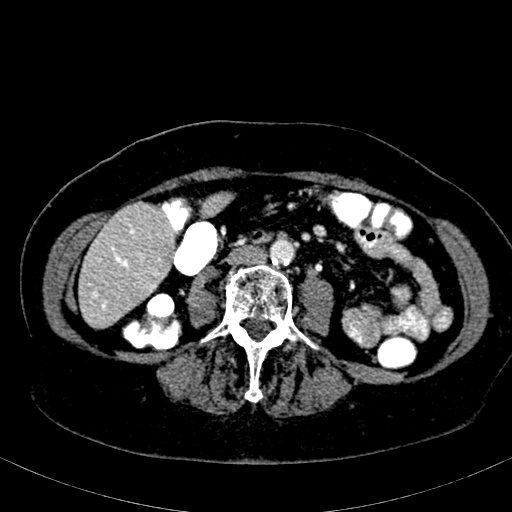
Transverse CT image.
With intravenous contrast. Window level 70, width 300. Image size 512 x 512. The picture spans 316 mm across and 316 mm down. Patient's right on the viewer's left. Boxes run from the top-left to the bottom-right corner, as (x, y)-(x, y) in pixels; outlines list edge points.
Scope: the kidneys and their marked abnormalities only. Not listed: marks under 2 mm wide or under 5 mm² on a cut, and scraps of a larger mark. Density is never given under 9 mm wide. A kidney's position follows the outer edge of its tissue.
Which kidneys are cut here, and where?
No kidney is on this slice, which lies less than 3 cm below the level of the kidneys.
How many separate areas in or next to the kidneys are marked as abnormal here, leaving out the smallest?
None.